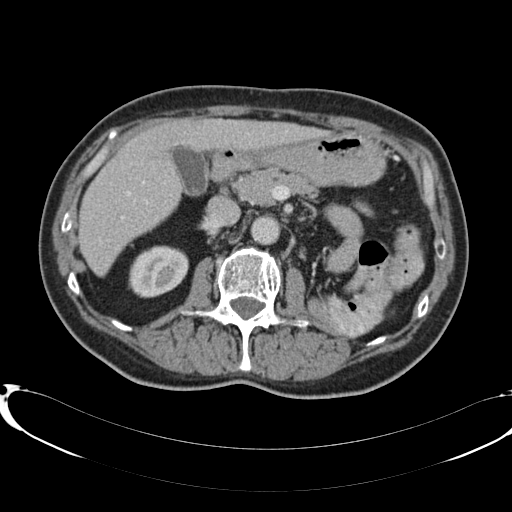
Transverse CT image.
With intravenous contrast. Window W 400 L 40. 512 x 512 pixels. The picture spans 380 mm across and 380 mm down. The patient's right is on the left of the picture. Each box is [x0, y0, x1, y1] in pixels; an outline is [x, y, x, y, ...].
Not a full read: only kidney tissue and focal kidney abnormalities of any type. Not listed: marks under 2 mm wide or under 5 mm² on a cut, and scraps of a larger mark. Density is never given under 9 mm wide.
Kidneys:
Right kidney [127, 245, 191, 299], at the level of its upper third. The left kidney is not seen on this cut.
No focal lesion is recorded in the right kidney on this cut.